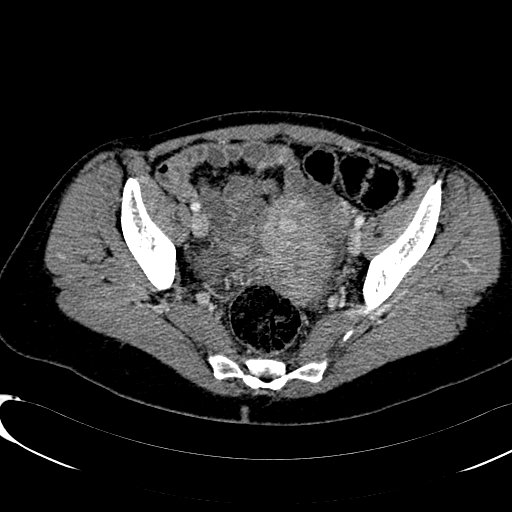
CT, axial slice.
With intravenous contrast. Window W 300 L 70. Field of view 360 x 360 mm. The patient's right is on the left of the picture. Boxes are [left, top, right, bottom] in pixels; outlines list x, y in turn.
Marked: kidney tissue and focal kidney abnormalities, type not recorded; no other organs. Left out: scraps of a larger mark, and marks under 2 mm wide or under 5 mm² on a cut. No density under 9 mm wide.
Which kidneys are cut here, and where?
This slice is about 11 cm below the level of the kidneys and shows no kidney.
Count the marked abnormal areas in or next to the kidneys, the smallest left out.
None.